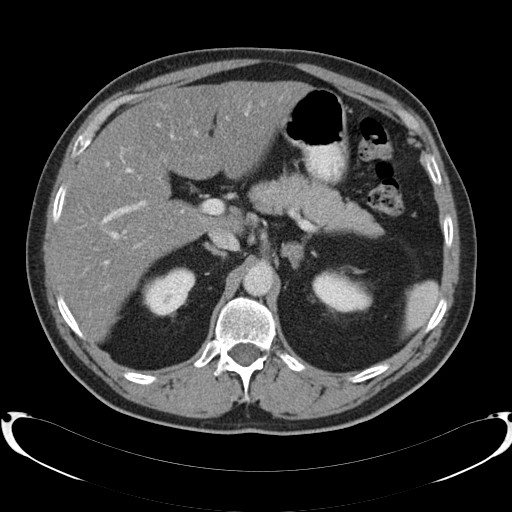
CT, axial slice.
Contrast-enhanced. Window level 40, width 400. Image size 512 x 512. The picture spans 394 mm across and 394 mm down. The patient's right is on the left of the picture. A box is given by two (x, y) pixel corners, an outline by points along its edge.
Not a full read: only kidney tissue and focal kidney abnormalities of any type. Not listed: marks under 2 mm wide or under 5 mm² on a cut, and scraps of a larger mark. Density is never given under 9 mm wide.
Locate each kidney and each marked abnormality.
Right kidney tissue: (143, 267)-(197, 318), cut through its upper pole. The left renal parenchyma is at (312, 271)-(372, 314), cut through its upper pole.
No focal abnormality is marked in either kidney on this image.